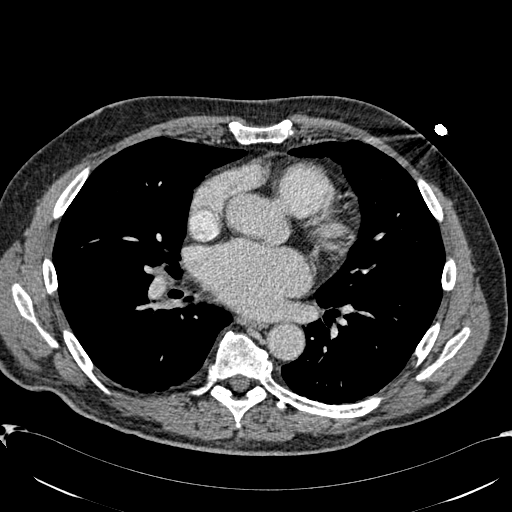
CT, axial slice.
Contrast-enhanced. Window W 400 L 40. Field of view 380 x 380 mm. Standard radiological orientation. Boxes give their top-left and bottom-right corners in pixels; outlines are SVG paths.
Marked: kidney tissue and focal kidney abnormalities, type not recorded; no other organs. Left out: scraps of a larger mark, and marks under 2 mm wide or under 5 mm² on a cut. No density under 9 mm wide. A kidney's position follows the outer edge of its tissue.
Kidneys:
The slice lies above the level of the kidney, by about 14 cm; no kidney tissue is cut.